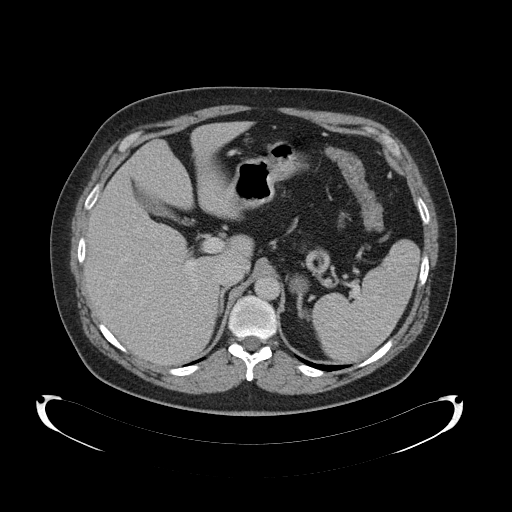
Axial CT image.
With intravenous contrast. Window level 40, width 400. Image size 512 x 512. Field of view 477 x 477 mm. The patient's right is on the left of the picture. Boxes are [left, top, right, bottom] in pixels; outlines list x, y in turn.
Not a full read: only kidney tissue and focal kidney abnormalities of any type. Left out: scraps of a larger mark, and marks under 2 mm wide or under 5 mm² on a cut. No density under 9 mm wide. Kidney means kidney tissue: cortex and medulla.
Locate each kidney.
No kidney is on this slice, which lies less than 3 cm above the level of the kidneys.
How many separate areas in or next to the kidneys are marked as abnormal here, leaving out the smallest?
None.